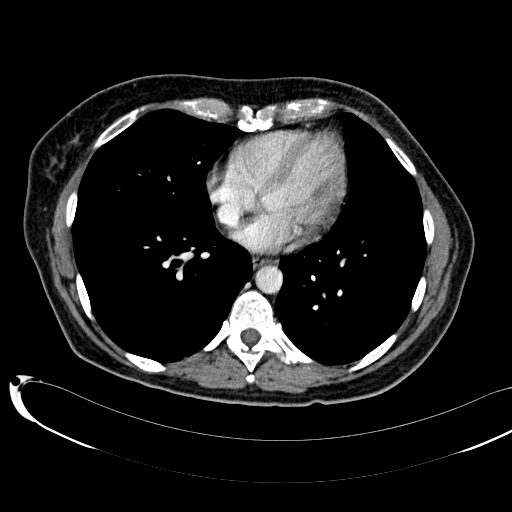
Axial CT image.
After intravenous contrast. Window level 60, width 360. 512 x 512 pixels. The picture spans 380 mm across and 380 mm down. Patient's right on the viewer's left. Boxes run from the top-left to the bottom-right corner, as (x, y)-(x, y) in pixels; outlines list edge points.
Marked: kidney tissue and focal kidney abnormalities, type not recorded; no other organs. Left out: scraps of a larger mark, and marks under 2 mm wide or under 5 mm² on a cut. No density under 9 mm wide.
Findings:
The slice lies above the level of the kidneys, by about 9 cm; no kidney tissue is cut.